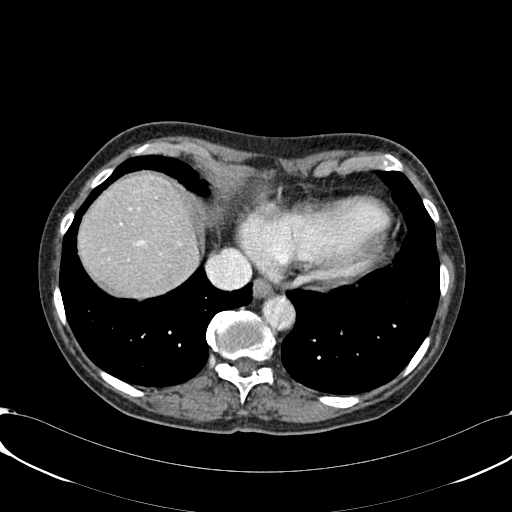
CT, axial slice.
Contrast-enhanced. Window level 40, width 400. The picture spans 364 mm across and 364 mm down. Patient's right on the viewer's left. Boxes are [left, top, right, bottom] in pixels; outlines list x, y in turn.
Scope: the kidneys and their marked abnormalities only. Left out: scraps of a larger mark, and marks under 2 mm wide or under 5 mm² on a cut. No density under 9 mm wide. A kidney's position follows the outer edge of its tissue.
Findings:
The slice lies above the level of the kidneys, by roughly 7 cm; no kidney tissue is cut.